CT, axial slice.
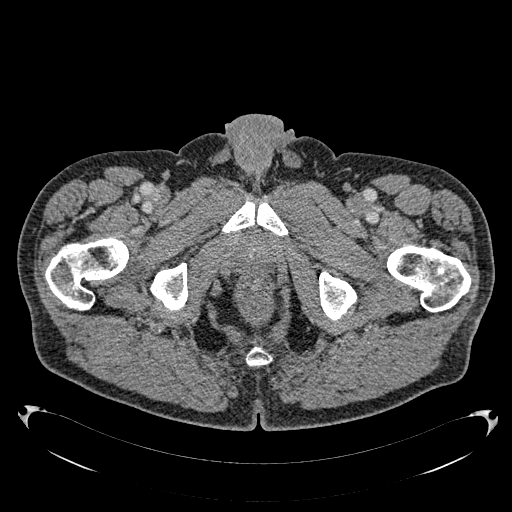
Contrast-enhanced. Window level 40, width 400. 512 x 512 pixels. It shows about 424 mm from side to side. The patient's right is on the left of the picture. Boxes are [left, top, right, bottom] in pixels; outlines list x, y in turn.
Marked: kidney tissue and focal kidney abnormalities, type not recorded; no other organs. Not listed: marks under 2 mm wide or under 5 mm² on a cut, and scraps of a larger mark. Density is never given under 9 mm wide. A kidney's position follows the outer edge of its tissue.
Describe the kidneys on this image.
No kidney is on this slice, which lies roughly 21 cm below the level of the kidney.